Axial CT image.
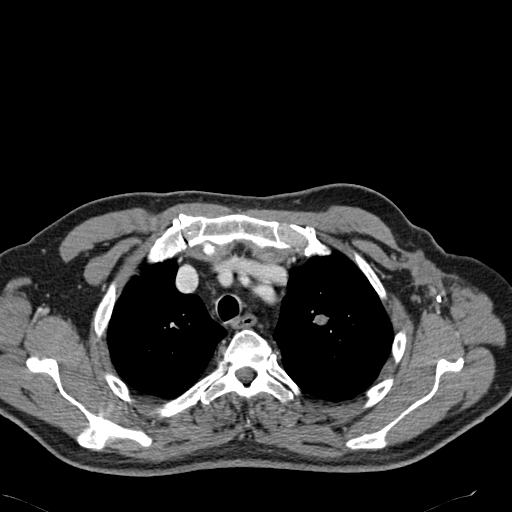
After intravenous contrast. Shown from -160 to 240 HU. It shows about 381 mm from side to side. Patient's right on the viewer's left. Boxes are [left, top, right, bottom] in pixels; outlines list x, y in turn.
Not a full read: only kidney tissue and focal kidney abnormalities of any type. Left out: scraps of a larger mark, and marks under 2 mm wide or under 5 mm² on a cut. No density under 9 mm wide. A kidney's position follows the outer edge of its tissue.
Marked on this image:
This slice is about 21 cm above the level of the kidneys and shows no kidney.